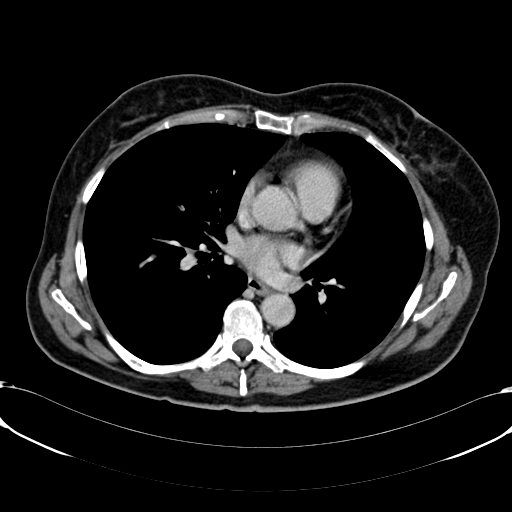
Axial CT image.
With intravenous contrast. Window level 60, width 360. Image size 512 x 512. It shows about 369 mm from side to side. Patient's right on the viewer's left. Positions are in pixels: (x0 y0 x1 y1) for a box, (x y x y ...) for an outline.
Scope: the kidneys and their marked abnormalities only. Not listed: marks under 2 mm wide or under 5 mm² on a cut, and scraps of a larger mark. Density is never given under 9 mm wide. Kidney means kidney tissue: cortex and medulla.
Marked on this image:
No kidney is on this slice, which lies about 12 cm above the level of the kidneys.